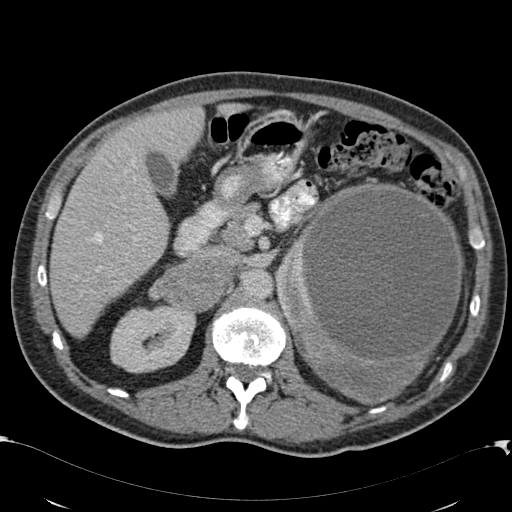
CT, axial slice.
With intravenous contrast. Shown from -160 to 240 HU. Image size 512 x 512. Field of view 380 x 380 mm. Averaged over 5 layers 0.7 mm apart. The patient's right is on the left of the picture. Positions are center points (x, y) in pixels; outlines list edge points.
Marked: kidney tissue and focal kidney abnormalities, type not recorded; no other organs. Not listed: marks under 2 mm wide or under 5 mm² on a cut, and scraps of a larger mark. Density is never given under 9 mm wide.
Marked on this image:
Right kidney tissue: outline (166, 305) (190, 313) (194, 317) (196, 317) (195, 331) (186, 352) (173, 364) (146, 373) (130, 373) (130, 371) (126, 370) (127, 368) (125, 367) (116, 365) (112, 358) (111, 345) (114, 334) (122, 320) (132, 311) (143, 310) (148, 312). Left kidney tissue: outline (320, 203) (323, 204) (305, 237) (303, 246) (303, 270) (305, 287) (311, 310) (318, 326) (331, 340) (341, 347) (356, 354) (371, 357) (396, 357) (411, 355) (419, 353) (436, 345) (429, 361) (413, 383) (404, 391) (390, 397) (389, 397) (391, 399) (388, 399) (383, 402) (361, 403) (357, 399) (346, 396) (345, 392) (322, 378) (309, 368) (304, 362) (292, 338) (289, 326) (286, 322) (286, 317) (286, 316) (284, 318) (282, 307) (279, 303) (277, 292) (277, 274) (279, 267) (281, 267) (309, 216).
| Finding and side | Description | Size on this cut | Attenuation | Position |
|---|---|---|---|---|
| focal lesion, left kidney | - | 134 x 123 mm | average density 15 HU, near water density, lower than the kidney tissue beside it (about 55 HU) | outline (364, 185) (395, 186) (413, 192) (429, 202) (450, 225) (453, 231) (454, 238) (459, 248) (461, 256) (461, 282) (459, 287) (458, 299) (453, 310) (453, 314) (443, 334) (436, 344) (420, 353) (397, 357) (370, 357) (352, 353) (337, 345) (323, 333) (318, 327) (309, 305) (303, 271) (303, 245) (305, 236) (325, 200) (348, 188) |
No focal lesion is recorded in the right kidney on this cut.